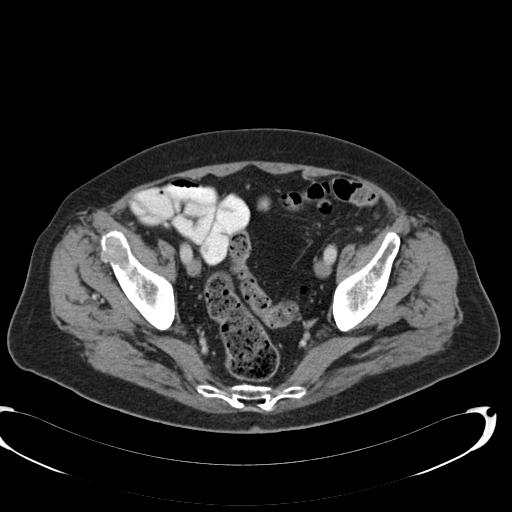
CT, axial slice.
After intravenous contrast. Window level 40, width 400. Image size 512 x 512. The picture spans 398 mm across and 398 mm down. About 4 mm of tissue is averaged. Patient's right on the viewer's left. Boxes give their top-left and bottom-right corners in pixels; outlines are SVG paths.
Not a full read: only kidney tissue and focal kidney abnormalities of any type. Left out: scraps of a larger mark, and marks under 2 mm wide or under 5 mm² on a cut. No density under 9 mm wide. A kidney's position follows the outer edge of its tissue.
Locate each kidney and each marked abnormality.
No kidney is on this slice, which lies roughly 14 cm below the level of the kidneys.